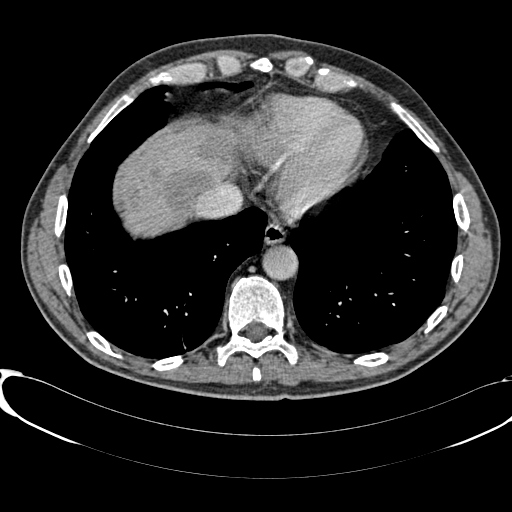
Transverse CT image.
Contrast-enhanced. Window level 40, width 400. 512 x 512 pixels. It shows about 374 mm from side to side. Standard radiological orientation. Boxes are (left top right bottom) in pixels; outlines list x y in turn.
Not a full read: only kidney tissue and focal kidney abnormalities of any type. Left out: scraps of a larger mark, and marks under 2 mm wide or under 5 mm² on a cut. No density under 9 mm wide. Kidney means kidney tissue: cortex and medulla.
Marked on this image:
This slice is about 5 cm above the level of the kidneys and shows no kidney.